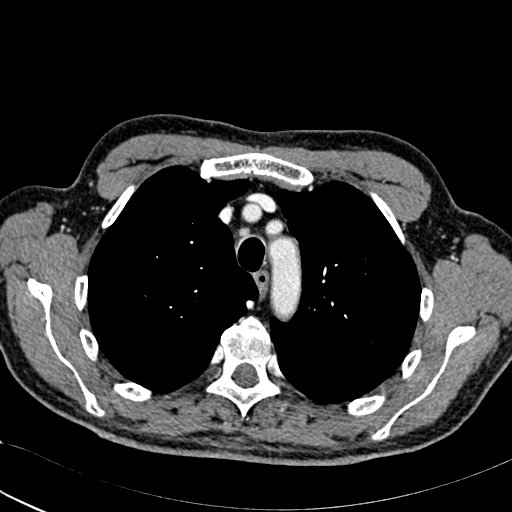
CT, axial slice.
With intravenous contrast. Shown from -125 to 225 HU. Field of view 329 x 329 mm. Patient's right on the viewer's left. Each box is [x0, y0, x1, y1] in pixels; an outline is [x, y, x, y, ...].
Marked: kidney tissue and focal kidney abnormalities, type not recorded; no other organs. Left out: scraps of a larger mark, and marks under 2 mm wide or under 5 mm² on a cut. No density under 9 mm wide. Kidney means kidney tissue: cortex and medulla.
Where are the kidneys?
No kidney is on this slice, which lies roughly 21 cm above the level of the kidney.
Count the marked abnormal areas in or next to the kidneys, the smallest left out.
None.